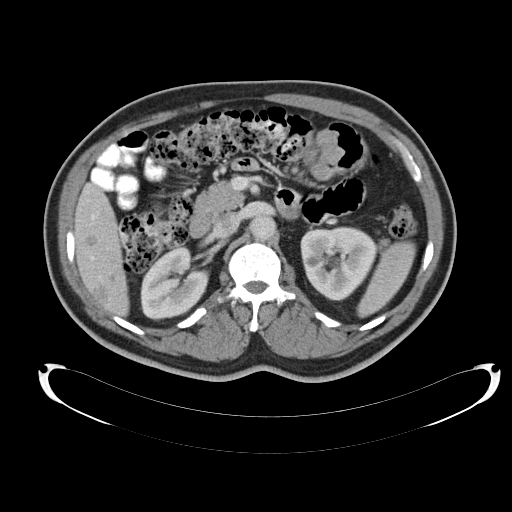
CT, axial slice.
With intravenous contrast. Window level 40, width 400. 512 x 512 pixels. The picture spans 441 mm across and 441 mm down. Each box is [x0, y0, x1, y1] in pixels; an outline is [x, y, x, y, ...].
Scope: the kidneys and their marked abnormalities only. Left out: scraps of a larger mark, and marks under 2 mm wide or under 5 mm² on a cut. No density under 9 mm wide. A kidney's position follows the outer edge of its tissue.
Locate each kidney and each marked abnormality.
Right kidney [140, 246, 209, 321], at the level of its interpolar region. Left kidney tissue: [299, 226, 378, 303]; the slice crosses its upper pole.
| Finding | Site and notes | Size | Density | Location |
|---|---|---|---|---|
| focal abnormality, left kidney | medial part | 10 x 8 mm | - | [306, 256, 320, 268] |
The right kidney shows no marked focal abnormality here.